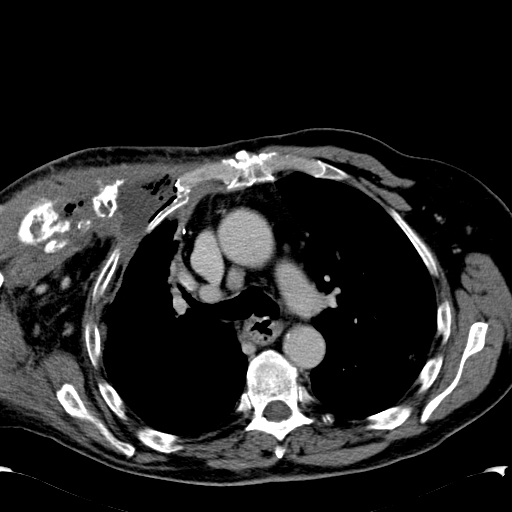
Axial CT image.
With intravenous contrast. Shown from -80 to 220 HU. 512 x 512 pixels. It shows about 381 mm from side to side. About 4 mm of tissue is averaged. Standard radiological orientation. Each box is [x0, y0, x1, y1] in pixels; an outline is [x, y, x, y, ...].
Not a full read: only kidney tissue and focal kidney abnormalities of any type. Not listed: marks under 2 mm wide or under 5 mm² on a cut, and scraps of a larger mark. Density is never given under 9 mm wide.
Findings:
No kidney is on this slice, which lies about 17 cm above the level of the kidneys.